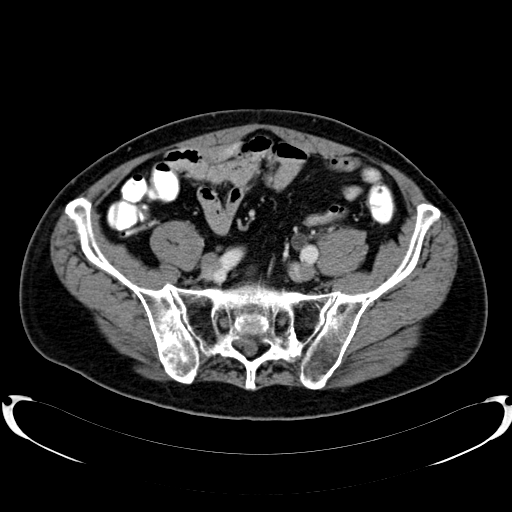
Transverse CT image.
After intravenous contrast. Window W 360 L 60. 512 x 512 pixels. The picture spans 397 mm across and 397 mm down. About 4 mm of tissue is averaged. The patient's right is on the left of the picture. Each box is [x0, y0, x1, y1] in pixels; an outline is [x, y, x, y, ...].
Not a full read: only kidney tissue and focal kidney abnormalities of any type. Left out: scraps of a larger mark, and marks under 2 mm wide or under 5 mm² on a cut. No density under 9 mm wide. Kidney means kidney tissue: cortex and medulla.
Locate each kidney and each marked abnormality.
This slice is roughly 7 cm below the level of the kidneys and shows no kidney.